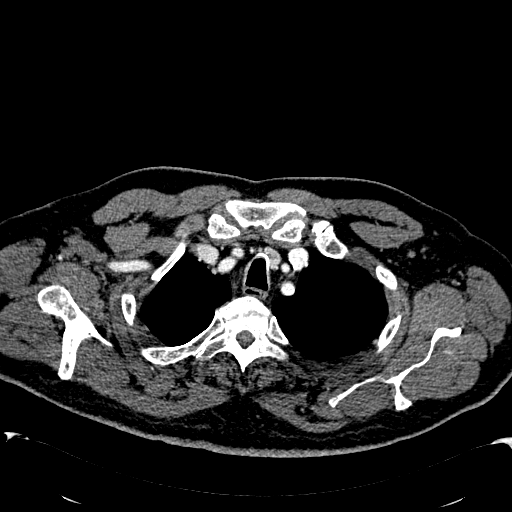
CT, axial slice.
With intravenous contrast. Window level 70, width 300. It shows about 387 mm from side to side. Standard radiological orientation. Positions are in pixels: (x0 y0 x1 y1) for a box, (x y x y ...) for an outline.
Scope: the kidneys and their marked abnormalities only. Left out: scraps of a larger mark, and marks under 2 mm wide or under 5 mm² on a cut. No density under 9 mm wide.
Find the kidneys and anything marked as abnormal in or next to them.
This slice is roughly 23 cm above the level of the kidneys and shows no kidney.